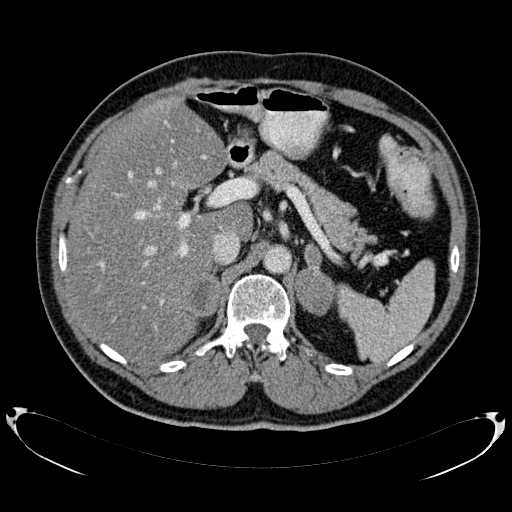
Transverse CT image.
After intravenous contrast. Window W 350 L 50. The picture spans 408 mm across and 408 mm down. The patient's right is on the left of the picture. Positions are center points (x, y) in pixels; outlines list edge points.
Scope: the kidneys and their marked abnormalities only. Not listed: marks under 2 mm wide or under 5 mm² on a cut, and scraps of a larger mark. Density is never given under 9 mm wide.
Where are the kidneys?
No kidney is on this slice, which lies less than 3 cm above the level of the kidneys.
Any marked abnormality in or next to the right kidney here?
No.
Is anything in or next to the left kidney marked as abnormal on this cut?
No.